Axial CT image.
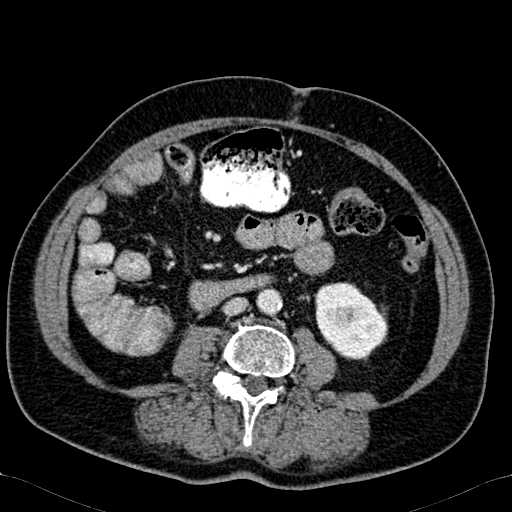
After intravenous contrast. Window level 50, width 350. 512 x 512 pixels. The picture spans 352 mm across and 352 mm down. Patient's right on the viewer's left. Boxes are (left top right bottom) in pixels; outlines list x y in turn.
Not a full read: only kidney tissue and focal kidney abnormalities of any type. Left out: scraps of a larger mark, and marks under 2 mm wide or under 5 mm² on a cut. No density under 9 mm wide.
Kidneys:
No right kidney on this image. The left renal parenchyma is at (314 281 390 361), cut through its lower third.
No focal lesion is recorded in the left kidney on this cut.